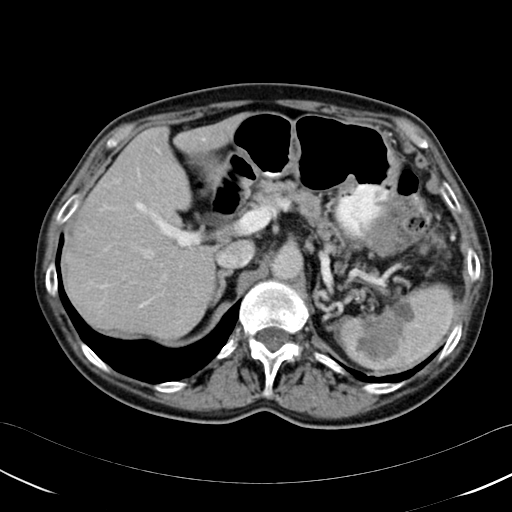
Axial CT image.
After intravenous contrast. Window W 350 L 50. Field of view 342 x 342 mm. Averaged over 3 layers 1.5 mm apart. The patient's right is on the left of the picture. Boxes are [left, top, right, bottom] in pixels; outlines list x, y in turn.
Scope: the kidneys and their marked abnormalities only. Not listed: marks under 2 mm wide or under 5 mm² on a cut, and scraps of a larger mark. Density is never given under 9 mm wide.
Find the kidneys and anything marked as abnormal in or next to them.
The slice lies above the level of the kidneys, by less than 3 cm; no kidney tissue is cut.